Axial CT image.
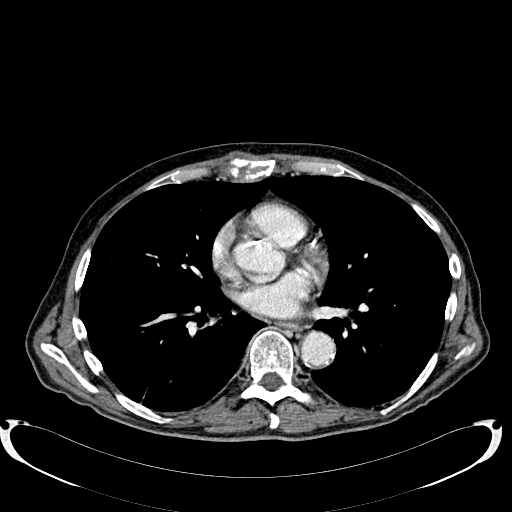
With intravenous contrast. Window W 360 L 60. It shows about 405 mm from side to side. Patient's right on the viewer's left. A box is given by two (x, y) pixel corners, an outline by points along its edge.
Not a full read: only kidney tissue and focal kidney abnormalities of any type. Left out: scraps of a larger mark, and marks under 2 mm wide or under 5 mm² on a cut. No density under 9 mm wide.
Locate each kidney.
No kidney is on this slice, which lies roughly 14 cm above the level of the kidney.
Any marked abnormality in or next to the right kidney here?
No.
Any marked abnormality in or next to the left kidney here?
No.